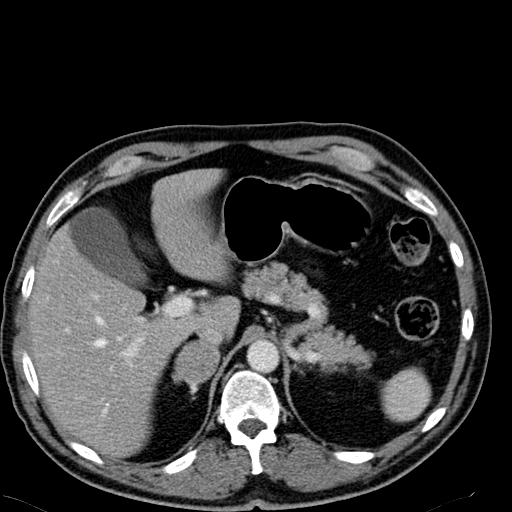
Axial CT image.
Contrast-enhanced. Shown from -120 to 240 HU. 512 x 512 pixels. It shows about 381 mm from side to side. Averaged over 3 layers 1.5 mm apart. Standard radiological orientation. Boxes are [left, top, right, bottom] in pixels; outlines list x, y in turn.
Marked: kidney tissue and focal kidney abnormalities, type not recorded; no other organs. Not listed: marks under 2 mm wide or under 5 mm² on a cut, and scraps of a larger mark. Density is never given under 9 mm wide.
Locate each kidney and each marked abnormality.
This slice is less than 3 cm above the level of the kidneys and shows no kidney.